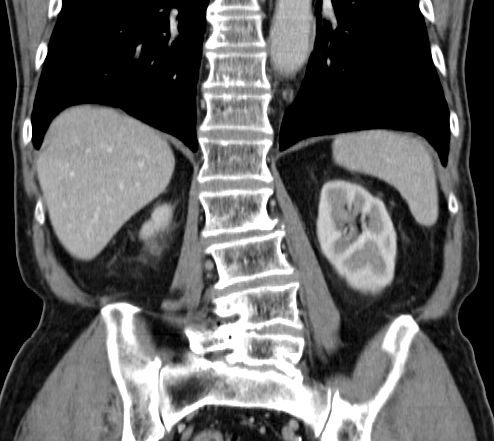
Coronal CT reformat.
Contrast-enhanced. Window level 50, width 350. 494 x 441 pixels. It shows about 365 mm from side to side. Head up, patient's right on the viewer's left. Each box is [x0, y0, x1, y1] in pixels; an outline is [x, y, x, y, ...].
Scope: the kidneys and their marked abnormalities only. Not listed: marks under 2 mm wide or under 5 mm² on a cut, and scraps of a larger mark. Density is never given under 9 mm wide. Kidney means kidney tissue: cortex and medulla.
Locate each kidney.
Right kidney tissue: outline [162, 205, 169, 205, 172, 212, 170, 215, 169, 225, 166, 231, 160, 237, 160, 240, 158, 243, 158, 249, 157, 250, 150, 250, 142, 237, 143, 226, 151, 218, 154, 210, 158, 206]. Left kidney tissue: outline [330, 180, 351, 181, 361, 185, 373, 195, 379, 197, 390, 214, 397, 239, 395, 270, 394, 277, 391, 283, 379, 292, 362, 291, 350, 286, 337, 273, 321, 249, 317, 233, 319, 201, 323, 185, 326, 181].
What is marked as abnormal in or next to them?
No focal abnormality is marked in the left kidney on this image.